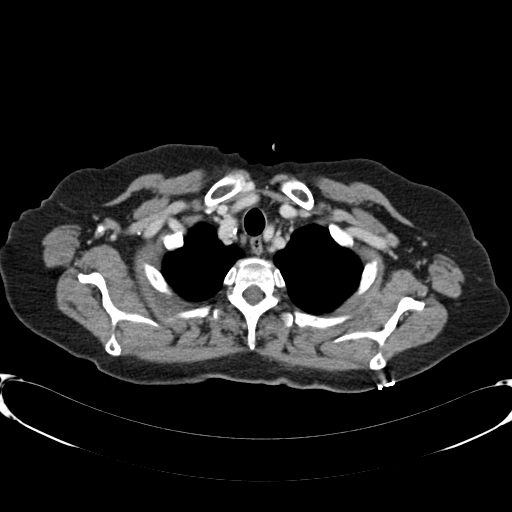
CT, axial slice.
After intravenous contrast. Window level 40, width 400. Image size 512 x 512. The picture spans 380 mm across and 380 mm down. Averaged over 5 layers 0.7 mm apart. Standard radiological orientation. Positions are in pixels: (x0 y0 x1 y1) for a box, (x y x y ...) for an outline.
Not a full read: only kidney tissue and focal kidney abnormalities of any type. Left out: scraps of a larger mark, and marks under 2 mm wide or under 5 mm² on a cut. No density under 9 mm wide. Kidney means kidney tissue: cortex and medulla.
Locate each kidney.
The slice lies above the level of the kidney, by roughly 28 cm; no kidney tissue is cut.
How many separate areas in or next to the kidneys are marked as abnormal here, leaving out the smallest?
None.